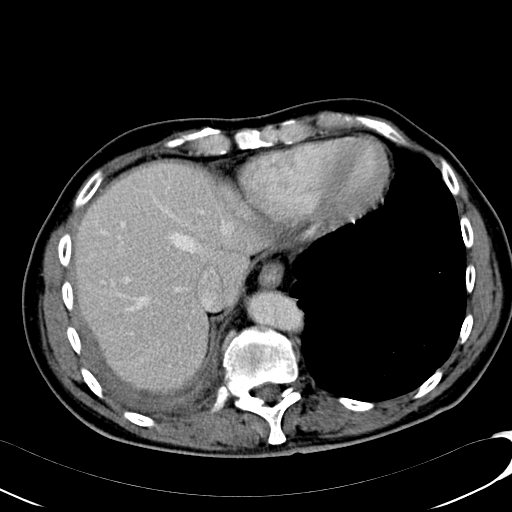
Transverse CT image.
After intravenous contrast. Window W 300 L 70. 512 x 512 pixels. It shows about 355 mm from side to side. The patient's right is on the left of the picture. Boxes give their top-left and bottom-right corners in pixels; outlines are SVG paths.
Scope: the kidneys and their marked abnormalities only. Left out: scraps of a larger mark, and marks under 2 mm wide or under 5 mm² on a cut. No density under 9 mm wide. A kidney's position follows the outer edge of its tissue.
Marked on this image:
This slice is roughly 4 cm above the level of the kidneys and shows no kidney.